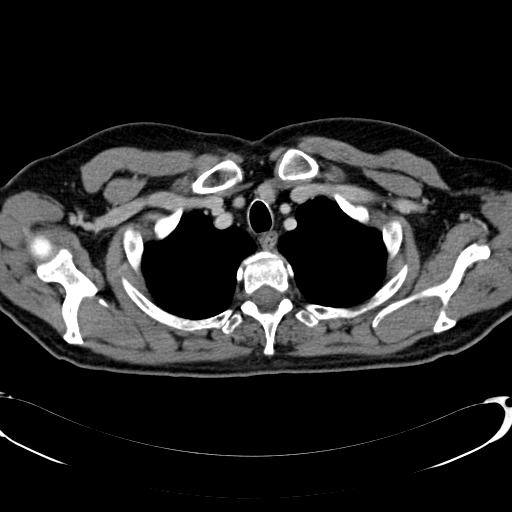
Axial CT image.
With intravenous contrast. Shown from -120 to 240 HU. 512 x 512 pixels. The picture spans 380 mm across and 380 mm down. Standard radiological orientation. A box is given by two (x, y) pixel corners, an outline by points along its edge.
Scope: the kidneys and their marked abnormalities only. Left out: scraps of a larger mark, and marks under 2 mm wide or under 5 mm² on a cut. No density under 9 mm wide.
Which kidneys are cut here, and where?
The slice lies above the level of the kidneys, by roughly 22 cm; no kidney tissue is cut.
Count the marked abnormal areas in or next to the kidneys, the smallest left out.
None.